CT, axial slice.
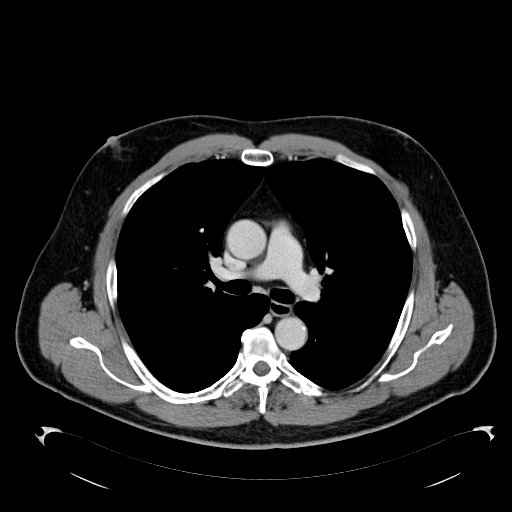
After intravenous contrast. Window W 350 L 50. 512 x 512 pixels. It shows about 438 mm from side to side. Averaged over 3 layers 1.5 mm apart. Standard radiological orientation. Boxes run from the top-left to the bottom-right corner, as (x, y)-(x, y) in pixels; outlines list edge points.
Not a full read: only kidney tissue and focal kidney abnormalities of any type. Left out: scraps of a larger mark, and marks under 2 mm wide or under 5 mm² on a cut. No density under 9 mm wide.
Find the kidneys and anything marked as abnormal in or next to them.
The slice lies above the level of the kidneys, by roughly 17 cm; no kidney tissue is cut.